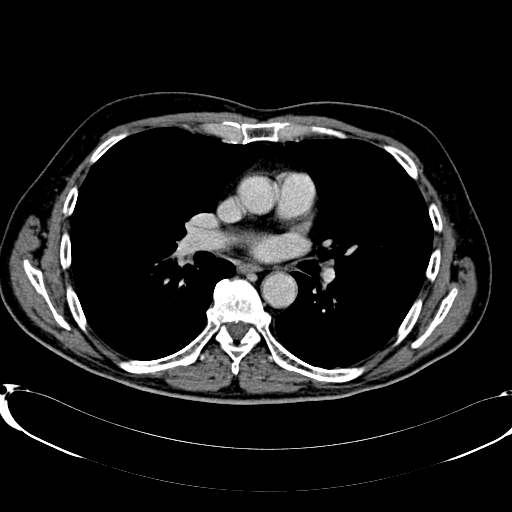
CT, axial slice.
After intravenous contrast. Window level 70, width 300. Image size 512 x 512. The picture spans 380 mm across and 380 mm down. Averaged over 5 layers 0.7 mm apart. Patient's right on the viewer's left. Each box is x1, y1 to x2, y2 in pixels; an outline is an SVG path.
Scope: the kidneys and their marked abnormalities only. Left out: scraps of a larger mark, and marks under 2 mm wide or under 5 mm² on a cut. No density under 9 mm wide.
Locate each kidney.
The slice lies above the level of the kidney, by roughly 18 cm; no kidney tissue is cut.
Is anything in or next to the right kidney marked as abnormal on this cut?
No.
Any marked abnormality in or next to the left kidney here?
No.